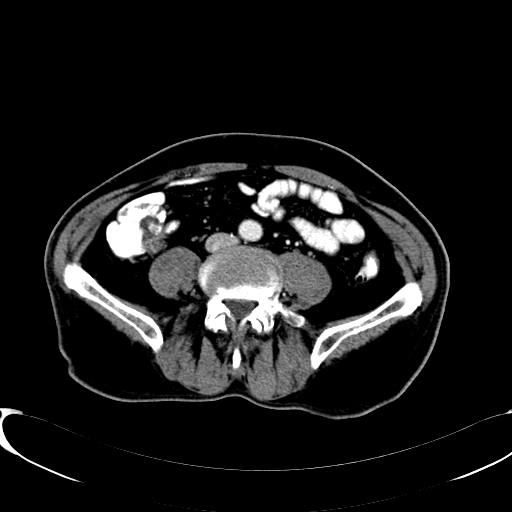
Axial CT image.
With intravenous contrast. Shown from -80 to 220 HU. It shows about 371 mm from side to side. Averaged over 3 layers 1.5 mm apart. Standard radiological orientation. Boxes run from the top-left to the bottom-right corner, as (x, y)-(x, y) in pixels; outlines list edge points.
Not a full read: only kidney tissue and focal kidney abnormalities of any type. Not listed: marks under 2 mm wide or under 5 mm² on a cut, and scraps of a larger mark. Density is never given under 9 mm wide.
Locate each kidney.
The slice lies below the level of the kidneys, by roughly 5 cm; no kidney tissue is cut.
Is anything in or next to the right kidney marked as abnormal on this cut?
No.
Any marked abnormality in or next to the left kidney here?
No.